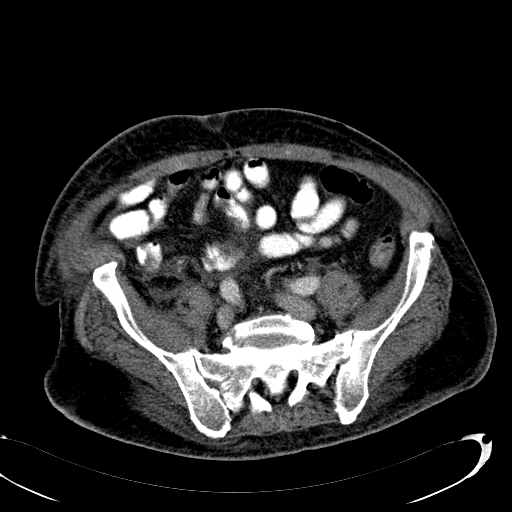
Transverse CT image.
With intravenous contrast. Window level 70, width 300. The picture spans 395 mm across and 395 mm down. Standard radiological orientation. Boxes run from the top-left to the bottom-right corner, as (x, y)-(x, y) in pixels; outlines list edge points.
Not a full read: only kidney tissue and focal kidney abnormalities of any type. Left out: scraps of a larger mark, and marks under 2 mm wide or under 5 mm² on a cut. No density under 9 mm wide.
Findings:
No kidney is on this slice, which lies about 3 cm below the level of the kidneys.